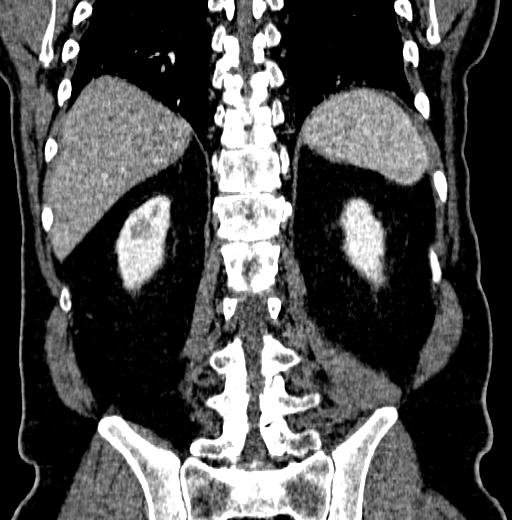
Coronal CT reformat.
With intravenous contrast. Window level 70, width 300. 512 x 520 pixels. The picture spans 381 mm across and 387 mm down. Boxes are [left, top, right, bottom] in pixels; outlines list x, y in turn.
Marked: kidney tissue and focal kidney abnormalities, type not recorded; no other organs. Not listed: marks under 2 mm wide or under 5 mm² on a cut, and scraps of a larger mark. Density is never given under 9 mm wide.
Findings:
The right renal parenchyma is at [114, 194, 171, 292]. Left kidney tissue: [338, 196, 388, 290].
No focal abnormality is marked in the right kidney on this image.